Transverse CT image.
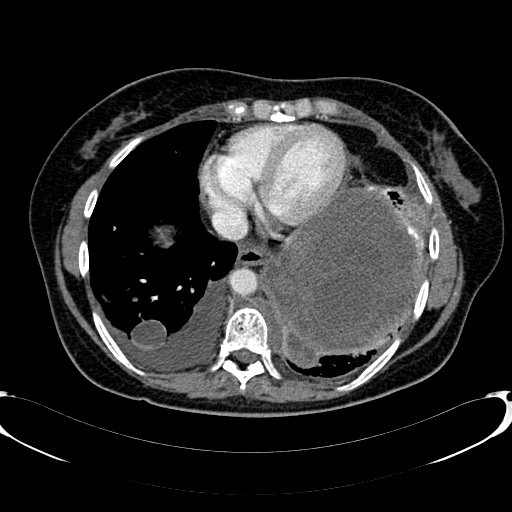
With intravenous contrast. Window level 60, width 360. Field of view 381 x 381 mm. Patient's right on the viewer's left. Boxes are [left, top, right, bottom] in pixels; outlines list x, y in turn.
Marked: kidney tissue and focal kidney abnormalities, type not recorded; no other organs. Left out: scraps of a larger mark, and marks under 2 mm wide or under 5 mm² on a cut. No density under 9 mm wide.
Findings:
No kidney is on this slice, which lies about 6 cm above the level of the kidneys.